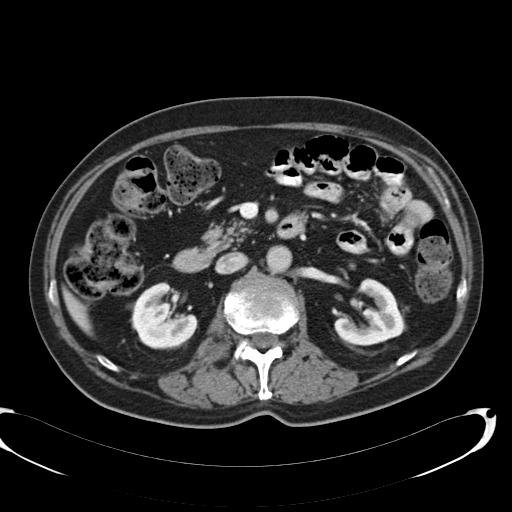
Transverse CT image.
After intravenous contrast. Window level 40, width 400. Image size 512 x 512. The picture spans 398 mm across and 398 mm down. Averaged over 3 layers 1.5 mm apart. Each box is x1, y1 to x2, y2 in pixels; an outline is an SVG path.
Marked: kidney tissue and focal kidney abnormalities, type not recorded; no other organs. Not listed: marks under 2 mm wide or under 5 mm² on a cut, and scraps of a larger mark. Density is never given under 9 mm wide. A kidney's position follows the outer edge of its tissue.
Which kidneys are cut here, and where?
Right kidney x1=130 y1=281 x2=200 y2=350; the slice crosses its interpolar region. Left kidney tissue: x1=332 y1=277 x2=406 y2=348, at the level of its interpolar region.
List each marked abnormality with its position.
The right kidney shows no marked lesion here.